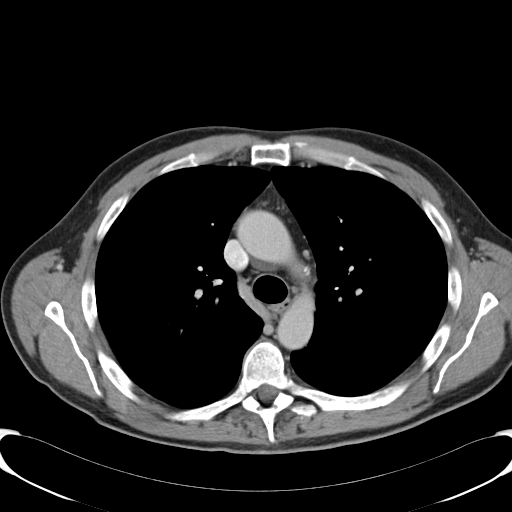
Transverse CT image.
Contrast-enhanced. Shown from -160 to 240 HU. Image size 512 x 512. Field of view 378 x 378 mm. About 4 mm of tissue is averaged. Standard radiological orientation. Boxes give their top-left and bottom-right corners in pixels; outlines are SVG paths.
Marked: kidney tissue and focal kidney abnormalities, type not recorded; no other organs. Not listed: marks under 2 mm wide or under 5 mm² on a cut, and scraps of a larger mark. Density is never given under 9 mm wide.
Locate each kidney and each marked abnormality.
No kidney is on this slice, which lies roughly 20 cm above the level of the kidney.